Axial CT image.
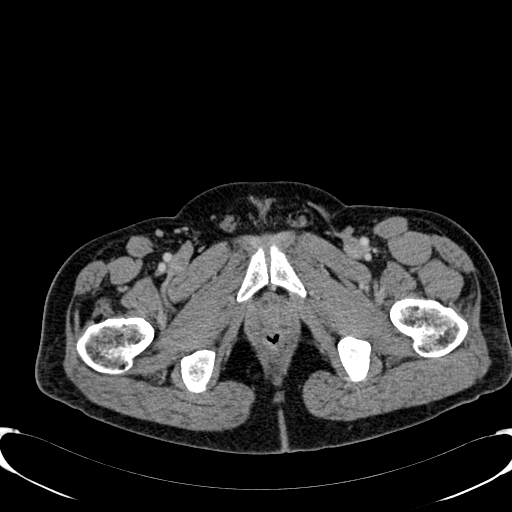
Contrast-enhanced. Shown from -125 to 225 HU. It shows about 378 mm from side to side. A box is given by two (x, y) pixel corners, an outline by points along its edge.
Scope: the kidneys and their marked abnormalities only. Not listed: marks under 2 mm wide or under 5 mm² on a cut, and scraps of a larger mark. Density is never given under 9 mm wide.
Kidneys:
This slice is about 18 cm below the level of the kidney and shows no kidney.